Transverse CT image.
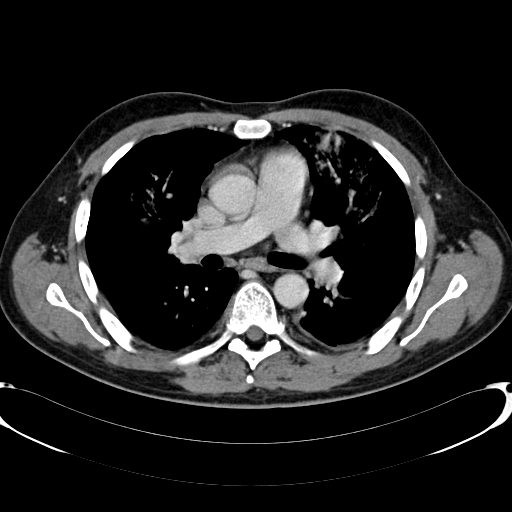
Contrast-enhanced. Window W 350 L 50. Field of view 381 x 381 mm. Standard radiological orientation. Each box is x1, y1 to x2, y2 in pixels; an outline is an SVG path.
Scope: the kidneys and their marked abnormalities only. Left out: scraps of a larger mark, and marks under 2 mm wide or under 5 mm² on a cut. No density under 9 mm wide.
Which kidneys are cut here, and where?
This slice is roughly 13 cm above the level of the kidneys and shows no kidney.
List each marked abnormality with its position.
None.